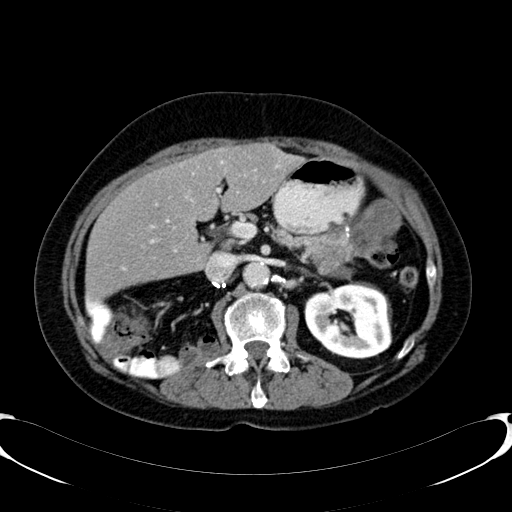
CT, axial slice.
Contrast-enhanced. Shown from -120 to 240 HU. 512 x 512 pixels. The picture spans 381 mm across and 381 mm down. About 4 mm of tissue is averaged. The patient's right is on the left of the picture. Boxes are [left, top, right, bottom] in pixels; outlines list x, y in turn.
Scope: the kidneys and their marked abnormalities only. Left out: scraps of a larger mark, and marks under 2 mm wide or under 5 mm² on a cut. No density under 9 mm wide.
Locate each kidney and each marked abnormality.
There is no right kidney. The left renal parenchyma is at [303, 283, 393, 361].
The left kidney shows no marked focal abnormality here.